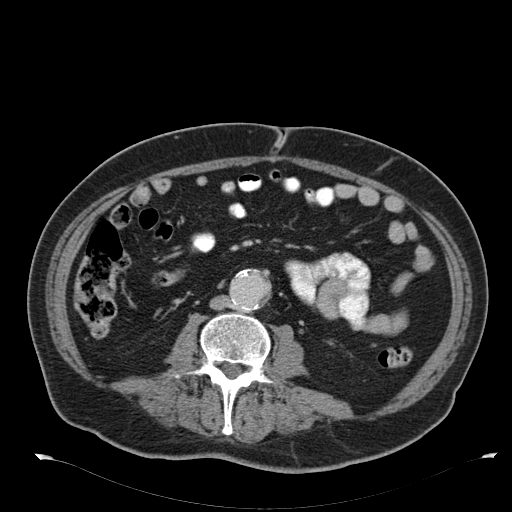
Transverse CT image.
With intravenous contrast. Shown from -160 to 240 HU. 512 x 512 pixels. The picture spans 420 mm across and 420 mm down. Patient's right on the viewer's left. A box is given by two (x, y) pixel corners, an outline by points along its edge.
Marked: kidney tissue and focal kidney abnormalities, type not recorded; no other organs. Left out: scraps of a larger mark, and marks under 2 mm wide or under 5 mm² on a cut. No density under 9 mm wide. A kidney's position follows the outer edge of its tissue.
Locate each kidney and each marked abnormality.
No kidney is on this slice, which lies less than 3 cm below the level of the kidneys.